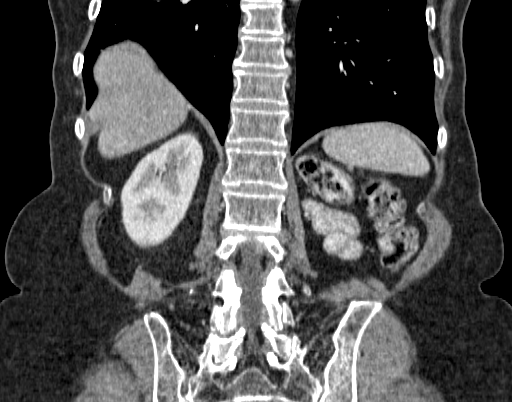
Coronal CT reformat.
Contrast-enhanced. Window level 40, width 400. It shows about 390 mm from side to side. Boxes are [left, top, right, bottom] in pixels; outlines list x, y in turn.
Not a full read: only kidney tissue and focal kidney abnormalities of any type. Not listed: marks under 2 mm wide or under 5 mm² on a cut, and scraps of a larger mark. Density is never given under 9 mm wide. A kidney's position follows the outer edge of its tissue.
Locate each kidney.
The right renal parenchyma is at [120, 130, 204, 248]. No left kidney on this image.
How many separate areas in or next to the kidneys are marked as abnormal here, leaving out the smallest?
None to list on this cut.